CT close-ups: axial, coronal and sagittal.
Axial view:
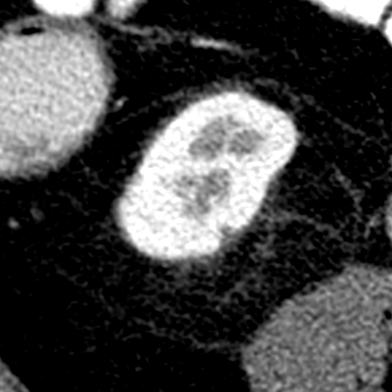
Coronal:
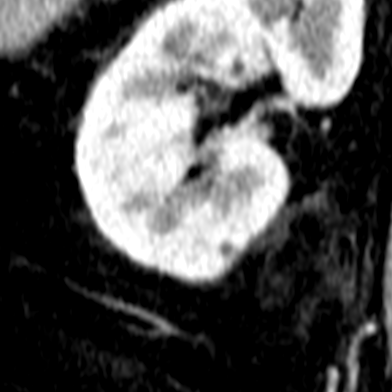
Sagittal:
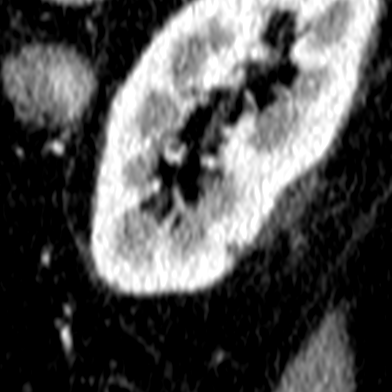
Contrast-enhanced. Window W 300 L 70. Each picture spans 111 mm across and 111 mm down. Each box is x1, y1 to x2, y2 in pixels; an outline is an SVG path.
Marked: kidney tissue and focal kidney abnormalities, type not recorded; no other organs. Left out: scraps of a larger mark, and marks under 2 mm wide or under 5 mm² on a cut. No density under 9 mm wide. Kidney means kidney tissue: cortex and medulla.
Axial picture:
The right renal parenchyma is at x1=115 y1=88 x2=301 y2=264, cut through its lower pole.
| Finding | Site and notes | Size | Density | Location |
|---|---|---|---|---|
| focal lesion, right kidney | posterior part | 7 x 6 mm | - | outline M223 222H226L229 225H232L237 230L240 231V235L238 238L229 246H225L222 243V236L220 233L217 232L219 229V226Z |
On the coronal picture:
Right kidney tissue: x1=72 y1=0 x2=369 y2=286 (cut off by the picture's edge).
| Finding | Site and notes | Size | Density | Location |
|---|---|---|---|---|
| focal lesion, right kidney | medial lower pole | - | - | x1=216 y1=242 x2=241 y2=258 |
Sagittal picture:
Right kidney tissue: x1=86 y1=0 x2=385 y2=302 (partly outside the picture).
| Finding | Site and notes | Size | Density | Location |
|---|---|---|---|---|
| focal lesion, right kidney | lower pole | - | - | x1=222 y1=243 x2=247 y2=258 |
The focal lesion at x1=215 y1=220 x2=242 y2=248 (axial), x1=216 y1=242 x2=241 y2=258 (coronal) and x1=222 y1=243 x2=247 y2=258 (sagittal) is one and the same: right kidney, posterior lower pole, 7 x 6 mm on the axial cut.